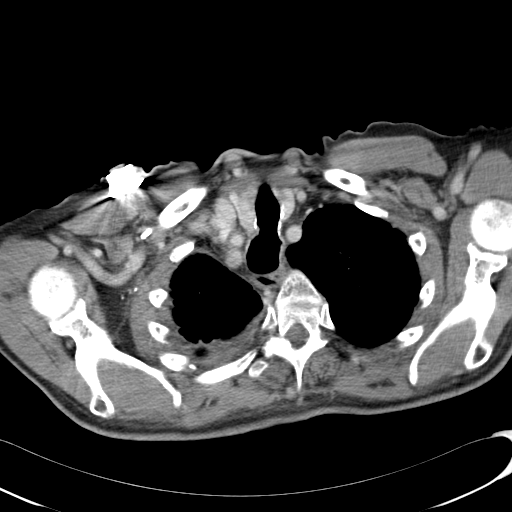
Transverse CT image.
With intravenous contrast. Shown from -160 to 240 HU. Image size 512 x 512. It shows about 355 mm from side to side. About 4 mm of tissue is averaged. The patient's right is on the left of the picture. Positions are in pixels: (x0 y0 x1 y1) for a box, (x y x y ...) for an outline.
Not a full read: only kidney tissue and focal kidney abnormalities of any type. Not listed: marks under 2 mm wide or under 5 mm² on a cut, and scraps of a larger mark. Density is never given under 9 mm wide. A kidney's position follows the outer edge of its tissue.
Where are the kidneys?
No kidney is on this slice, which lies roughly 23 cm above the level of the kidneys.
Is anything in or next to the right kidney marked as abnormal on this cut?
No.
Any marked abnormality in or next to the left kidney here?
No.